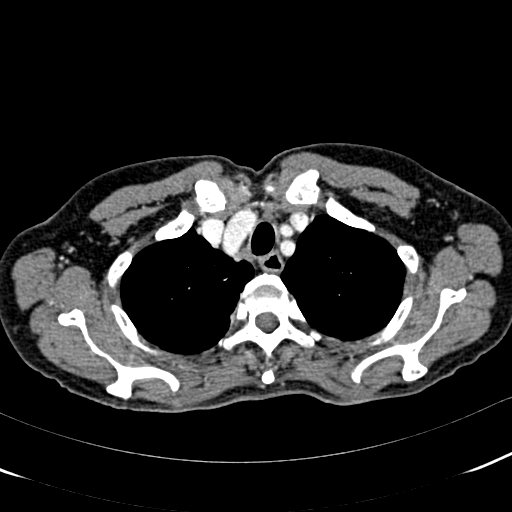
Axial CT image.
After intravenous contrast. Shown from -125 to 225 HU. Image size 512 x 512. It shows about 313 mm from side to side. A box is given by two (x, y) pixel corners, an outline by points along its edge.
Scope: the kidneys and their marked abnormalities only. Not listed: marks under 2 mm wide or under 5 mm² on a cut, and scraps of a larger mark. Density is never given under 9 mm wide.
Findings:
No kidney is on this slice, which lies about 20 cm above the level of the kidneys.